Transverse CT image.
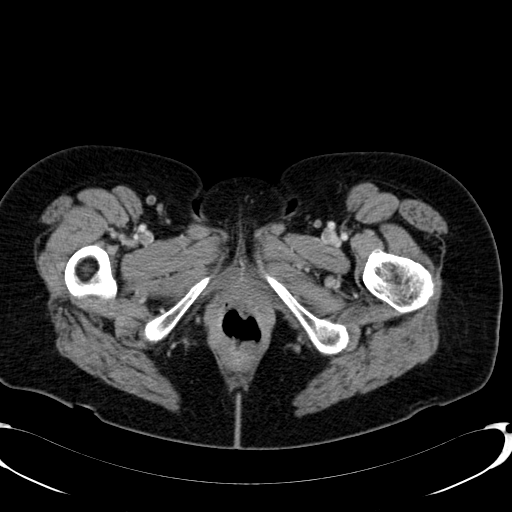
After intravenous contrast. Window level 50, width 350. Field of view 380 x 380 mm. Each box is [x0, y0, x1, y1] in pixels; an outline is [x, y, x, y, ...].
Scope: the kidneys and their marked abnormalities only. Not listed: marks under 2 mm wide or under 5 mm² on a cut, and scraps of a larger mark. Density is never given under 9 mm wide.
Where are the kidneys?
The slice lies below the level of the kidneys, by about 21 cm; no kidney tissue is cut.
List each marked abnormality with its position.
None.